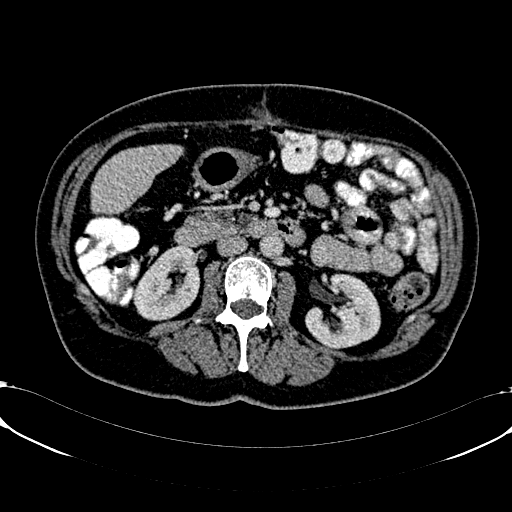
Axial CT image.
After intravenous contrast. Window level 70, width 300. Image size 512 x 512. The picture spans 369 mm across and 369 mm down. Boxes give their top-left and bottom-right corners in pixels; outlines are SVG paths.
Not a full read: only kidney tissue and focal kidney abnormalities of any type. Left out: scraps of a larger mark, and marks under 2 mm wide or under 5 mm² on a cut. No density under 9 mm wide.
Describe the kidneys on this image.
Right kidney tissue: outline M178 246H186L189 249H191L194 253L195 266H197L200 274V287L196 298L188 308L169 319H146L139 314L134 305L135 292L138 283L142 276L164 251L172 247Z. Left kidney tissue: outline M336 274H349L365 282L374 293L381 315L380 330L375 337L371 340L348 348L338 349L328 347L315 339L311 336L305 325L306 314L309 309L313 307L320 309L323 314L322 317L325 320L329 321L330 330L333 331L344 323L339 319L338 312L344 308H351L353 305L343 293L340 291L338 292V287L331 286L330 278Z.
[{"finding": "lesion", "kidney": "right", "notes": "smaller than 5 mm in this plane", "location": "x1=186 y1=287 x2=192 y2=293"}]
The left kidney shows no marked lesion here.